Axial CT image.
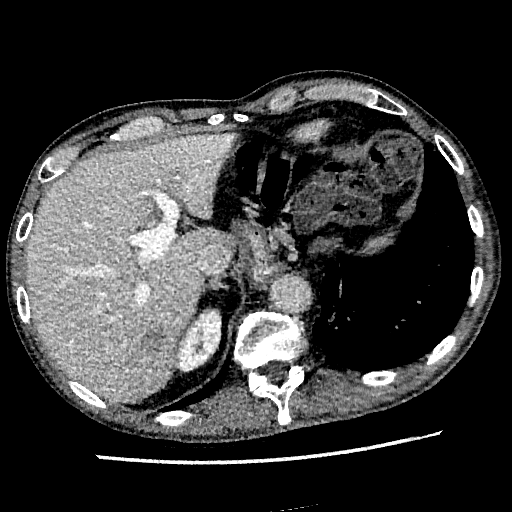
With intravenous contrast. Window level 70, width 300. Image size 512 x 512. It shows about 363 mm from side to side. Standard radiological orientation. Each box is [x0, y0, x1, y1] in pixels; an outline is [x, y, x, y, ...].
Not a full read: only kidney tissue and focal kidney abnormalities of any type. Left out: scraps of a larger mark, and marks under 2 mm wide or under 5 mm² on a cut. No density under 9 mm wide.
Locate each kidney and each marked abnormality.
Right kidney [174, 308, 223, 373]; the slice crosses its upper third. The left kidney is not seen on this cut.
The right kidney shows no marked lesion here.